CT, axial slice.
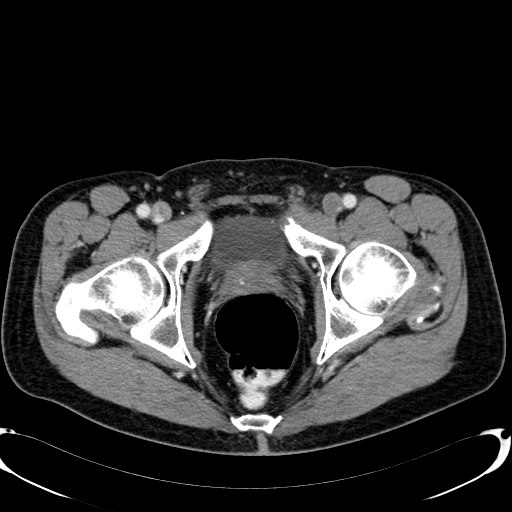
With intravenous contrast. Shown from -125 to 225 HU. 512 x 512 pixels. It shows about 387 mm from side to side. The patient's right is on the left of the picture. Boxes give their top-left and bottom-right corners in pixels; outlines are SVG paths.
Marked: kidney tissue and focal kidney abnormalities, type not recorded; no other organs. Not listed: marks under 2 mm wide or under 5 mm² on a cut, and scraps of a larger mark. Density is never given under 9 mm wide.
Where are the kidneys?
This slice is roughly 23 cm below the level of the kidney and shows no kidney.
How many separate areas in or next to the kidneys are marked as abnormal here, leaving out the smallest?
None.